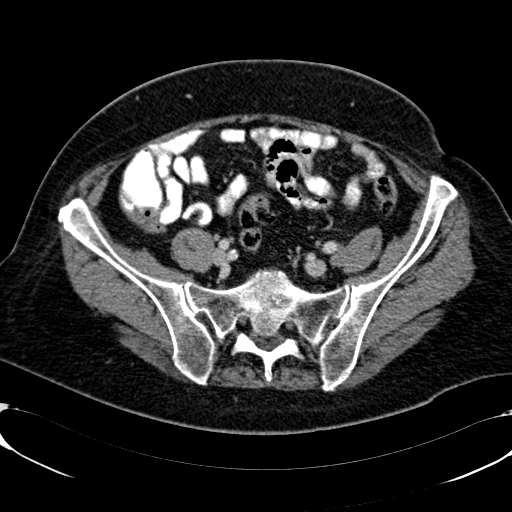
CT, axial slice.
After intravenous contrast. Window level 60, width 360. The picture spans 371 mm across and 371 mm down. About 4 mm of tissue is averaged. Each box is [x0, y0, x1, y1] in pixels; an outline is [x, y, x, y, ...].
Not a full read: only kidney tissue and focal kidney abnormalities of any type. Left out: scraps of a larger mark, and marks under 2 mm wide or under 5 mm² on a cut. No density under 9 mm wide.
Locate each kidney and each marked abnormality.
This slice is about 7 cm below the level of the kidneys and shows no kidney.